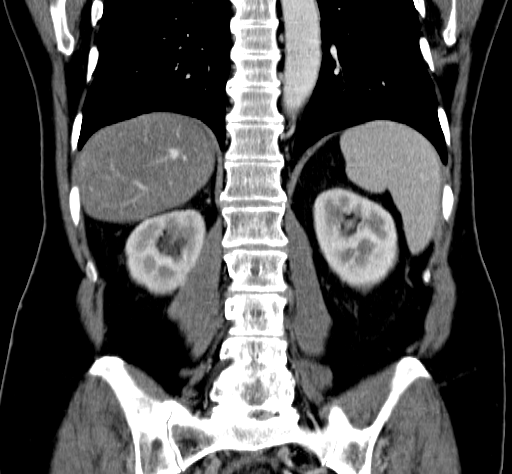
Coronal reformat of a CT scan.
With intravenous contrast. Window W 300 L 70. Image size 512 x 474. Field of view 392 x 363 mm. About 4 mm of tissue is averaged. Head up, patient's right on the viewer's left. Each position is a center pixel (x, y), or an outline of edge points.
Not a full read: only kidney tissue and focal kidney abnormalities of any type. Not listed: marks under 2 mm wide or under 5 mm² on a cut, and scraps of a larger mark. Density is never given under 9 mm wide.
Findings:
Right kidney tissue: outline (185, 208) (194, 208) (197, 210) (201, 214) (205, 222) (205, 238) (199, 258) (190, 272) (185, 277) (183, 283) (173, 292) (164, 295) (149, 291) (146, 287) (137, 283) (131, 276) (131, 273) (128, 268) (126, 252) (128, 238) (133, 230) (142, 221) (152, 217) (156, 217) (160, 214). Left kidney tissue: outline (333, 186) (341, 186) (348, 190) (352, 190) (357, 194) (370, 199) (373, 202) (377, 202) (383, 206) (391, 214) (393, 218) (397, 233) (397, 259) (388, 275) (383, 280) (372, 287) (354, 287) (342, 280) (329, 266) (320, 248) (314, 224) (314, 206) (317, 196) (324, 190) (327, 190).
The left kidney shows no marked lesion here.